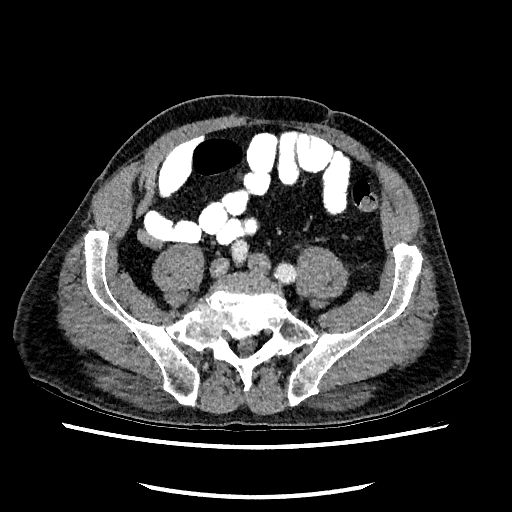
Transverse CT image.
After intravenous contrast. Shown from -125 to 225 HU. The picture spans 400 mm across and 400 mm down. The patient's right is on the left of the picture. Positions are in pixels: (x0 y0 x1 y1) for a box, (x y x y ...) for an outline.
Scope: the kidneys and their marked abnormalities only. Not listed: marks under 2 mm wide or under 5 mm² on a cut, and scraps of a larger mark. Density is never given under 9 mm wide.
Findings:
The slice lies below the level of the kidneys, by roughly 7 cm; no kidney tissue is cut.